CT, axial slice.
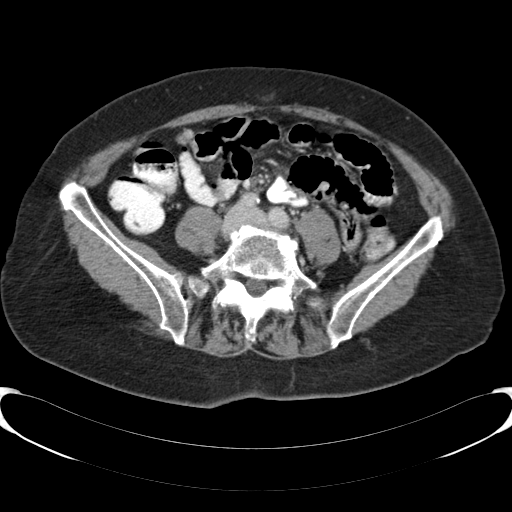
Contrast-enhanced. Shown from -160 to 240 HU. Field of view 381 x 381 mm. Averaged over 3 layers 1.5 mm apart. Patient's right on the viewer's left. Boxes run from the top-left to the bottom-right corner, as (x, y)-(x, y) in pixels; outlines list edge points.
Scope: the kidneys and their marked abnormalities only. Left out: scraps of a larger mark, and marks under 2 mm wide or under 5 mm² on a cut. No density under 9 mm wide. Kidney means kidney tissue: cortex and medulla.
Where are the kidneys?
No kidney is on this slice, which lies less than 3 cm below the level of the kidneys.
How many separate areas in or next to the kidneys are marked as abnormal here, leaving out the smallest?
None.